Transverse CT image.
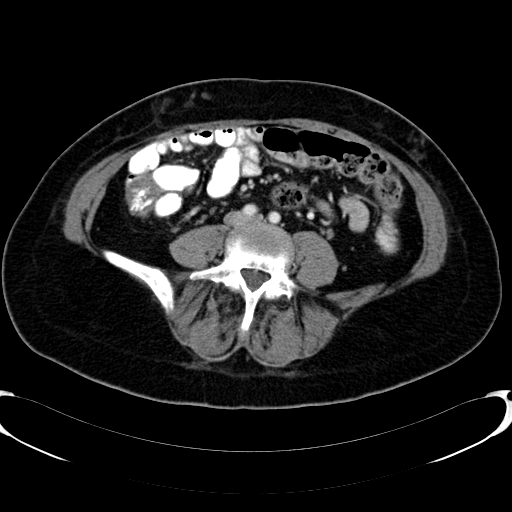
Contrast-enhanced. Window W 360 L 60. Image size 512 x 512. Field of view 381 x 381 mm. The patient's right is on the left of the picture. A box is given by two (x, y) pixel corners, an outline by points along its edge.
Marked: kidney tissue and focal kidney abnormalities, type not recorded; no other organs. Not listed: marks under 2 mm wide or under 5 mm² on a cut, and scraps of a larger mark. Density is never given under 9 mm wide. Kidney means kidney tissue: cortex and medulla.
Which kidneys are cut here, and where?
No kidney is on this slice, which lies less than 3 cm below the level of the kidneys.
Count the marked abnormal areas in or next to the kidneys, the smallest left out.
None.